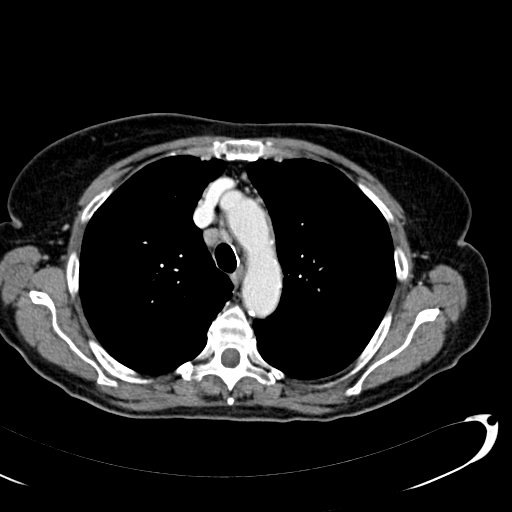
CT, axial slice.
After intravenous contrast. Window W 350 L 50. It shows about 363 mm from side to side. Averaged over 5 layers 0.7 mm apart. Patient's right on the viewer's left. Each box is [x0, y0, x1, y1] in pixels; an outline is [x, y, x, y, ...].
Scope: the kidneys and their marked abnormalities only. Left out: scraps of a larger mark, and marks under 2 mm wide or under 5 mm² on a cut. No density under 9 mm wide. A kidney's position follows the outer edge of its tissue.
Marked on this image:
This slice is roughly 19 cm above the level of the kidneys and shows no kidney.